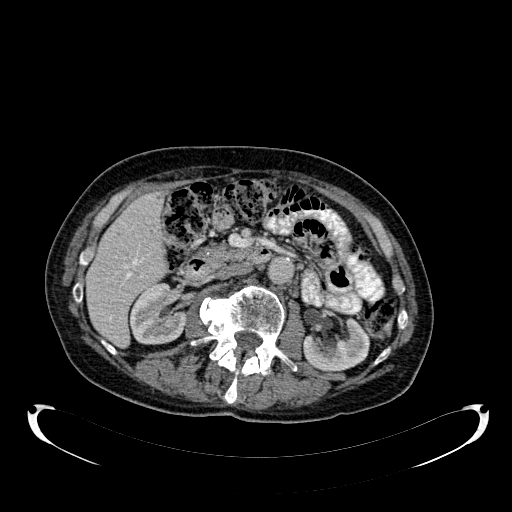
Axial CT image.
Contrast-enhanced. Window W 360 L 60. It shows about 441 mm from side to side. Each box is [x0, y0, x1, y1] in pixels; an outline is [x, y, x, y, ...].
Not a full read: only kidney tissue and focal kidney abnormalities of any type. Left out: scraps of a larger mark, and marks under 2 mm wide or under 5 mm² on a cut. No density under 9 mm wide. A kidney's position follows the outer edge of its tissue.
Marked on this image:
Right kidney [128, 281, 188, 347], cut through its middle third. Left kidney tissue: [302, 316, 372, 375], at the level of its middle third.
No focal abnormality is marked in either kidney on this image.